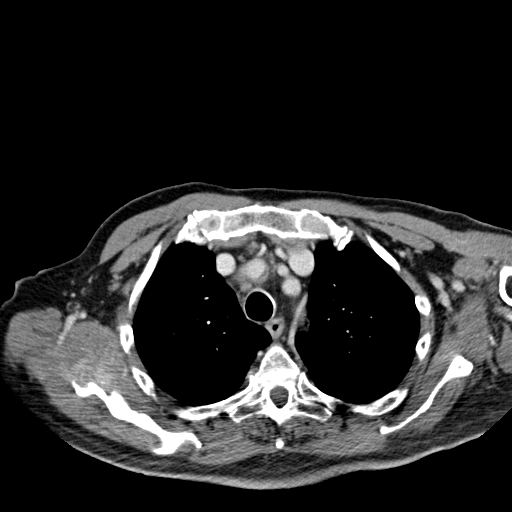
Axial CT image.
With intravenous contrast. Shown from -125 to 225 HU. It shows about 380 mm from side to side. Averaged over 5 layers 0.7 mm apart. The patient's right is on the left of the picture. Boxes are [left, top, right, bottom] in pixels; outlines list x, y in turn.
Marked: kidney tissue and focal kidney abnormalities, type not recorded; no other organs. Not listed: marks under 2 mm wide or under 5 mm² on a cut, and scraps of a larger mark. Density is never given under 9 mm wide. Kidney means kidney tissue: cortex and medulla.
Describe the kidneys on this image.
This slice is roughly 22 cm above the level of the kidney and shows no kidney.